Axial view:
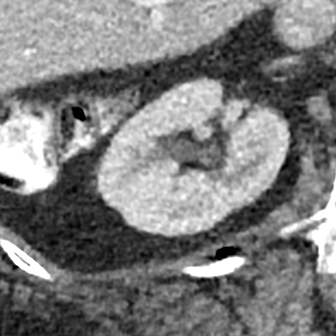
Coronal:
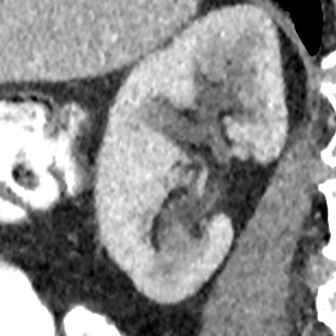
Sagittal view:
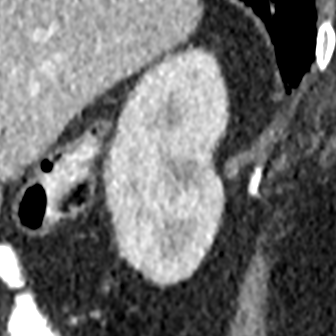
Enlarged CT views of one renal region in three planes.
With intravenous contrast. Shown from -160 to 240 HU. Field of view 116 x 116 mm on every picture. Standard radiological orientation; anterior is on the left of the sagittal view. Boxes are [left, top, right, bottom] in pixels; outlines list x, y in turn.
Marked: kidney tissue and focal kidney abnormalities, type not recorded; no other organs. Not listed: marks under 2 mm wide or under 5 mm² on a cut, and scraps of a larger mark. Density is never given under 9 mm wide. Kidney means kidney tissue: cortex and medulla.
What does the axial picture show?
Right kidney [93, 78, 291, 237]; the slice crosses its interpolar region.
No lesion is recorded in the right kidney on this cut.
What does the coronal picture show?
The right renal parenchyma is at [91, 1, 291, 306].
No lesion is recorded in the right kidney on this cut.
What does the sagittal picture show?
Right kidney tissue: [101, 49, 229, 289].
The right kidney shows no marked lesion here.